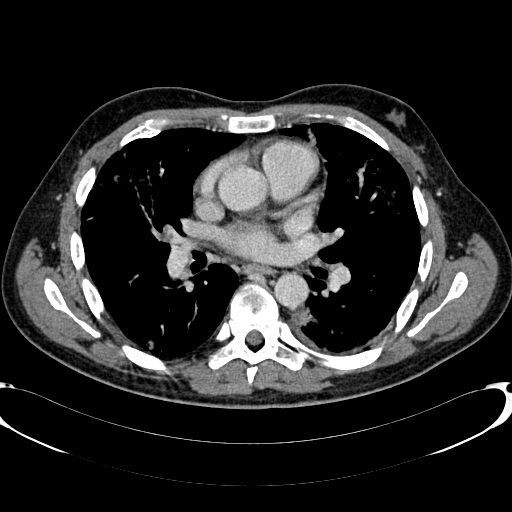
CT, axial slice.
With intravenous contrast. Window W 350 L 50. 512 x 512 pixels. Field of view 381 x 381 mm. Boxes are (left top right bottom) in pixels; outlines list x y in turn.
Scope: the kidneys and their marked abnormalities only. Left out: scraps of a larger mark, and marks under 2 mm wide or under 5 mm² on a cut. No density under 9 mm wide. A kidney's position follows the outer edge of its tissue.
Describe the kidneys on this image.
This slice is roughly 12 cm above the level of the kidneys and shows no kidney.